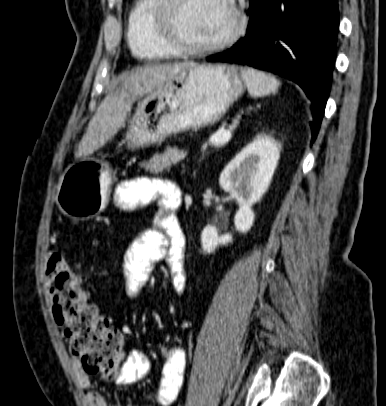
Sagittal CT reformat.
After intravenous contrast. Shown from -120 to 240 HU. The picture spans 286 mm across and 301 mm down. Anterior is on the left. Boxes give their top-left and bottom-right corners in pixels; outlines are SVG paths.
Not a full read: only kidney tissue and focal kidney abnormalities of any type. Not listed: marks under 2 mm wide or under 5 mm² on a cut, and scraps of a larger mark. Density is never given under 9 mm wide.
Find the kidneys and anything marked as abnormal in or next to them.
Left kidney tissue: in two parts, outline M207 224H212L215 226L221 234L229 233L232 238L228 243L224 245H218L212 253H206L203 250L201 243V234L203 229Z and outline M262 131H266L271 135L279 144V160L267 191L261 197L259 202L253 206L255 218L253 220L251 228L247 232H237L234 228V217L239 209V206L232 200L226 192L222 190L220 186L221 172L229 163L230 160Z.
No focal abnormality is marked in the left kidney on this image.